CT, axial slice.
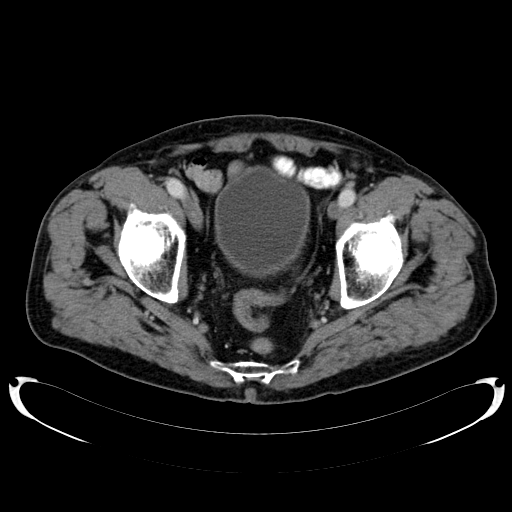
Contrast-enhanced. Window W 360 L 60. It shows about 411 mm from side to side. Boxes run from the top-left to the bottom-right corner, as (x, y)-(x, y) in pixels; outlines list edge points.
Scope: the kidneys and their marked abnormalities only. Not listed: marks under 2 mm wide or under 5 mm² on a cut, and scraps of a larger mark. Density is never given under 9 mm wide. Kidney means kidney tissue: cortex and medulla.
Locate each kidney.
This slice is about 12 cm below the level of the kidneys and shows no kidney.
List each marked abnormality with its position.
None.